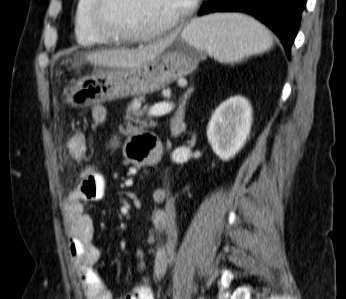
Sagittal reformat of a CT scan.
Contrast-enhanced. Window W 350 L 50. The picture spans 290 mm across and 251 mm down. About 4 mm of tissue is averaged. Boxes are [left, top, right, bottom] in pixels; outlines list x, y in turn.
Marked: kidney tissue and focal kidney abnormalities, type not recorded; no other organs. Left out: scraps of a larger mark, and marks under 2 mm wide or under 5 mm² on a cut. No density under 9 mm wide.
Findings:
The left renal parenchyma is at [205, 93, 254, 163].
No abnormality is recorded in the left kidney on this cut.